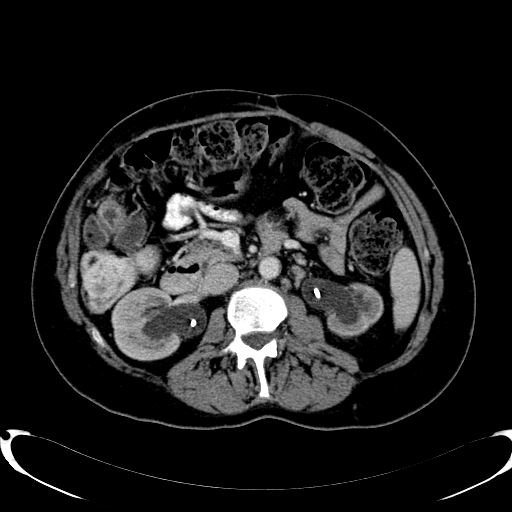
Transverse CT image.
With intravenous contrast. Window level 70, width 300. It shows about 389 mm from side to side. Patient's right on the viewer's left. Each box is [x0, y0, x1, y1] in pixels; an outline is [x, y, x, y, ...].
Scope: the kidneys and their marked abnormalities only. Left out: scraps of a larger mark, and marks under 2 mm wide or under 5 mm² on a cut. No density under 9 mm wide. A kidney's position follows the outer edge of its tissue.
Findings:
Right kidney [110, 286, 182, 363]. The left renal parenchyma is at [325, 281, 386, 340]; the slice crosses its middle third.
No focal abnormality is marked in either kidney on this image.